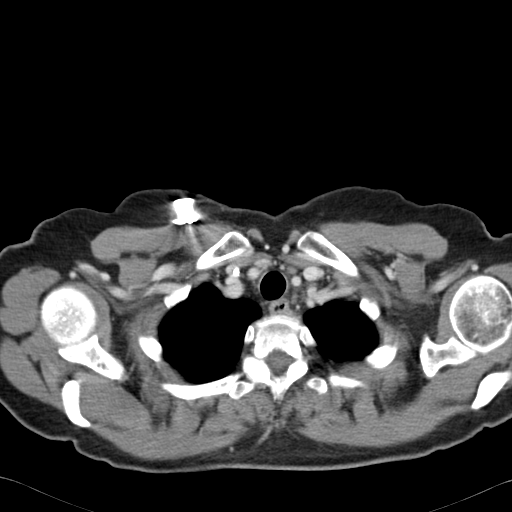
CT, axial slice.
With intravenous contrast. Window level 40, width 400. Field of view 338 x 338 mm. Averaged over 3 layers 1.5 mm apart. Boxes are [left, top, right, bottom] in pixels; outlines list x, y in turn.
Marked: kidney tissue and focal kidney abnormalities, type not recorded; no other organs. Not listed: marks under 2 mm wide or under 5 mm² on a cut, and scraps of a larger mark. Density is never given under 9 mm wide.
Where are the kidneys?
The slice lies above the level of the kidneys, by about 21 cm; no kidney tissue is cut.
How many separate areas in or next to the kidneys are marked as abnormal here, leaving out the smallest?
None.